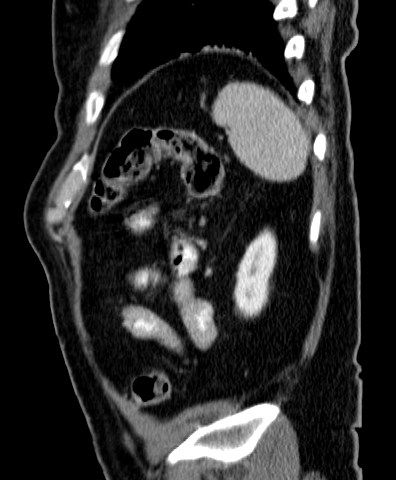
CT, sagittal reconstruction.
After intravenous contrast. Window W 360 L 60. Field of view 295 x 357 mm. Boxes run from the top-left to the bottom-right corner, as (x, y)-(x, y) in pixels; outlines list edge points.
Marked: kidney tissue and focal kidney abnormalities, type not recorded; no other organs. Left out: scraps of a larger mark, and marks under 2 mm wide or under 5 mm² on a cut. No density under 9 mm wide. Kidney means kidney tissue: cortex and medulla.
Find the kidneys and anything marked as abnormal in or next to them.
Left kidney tissue: outline (263, 232) (271, 232) (275, 236) (277, 245) (276, 264) (274, 267) (274, 271) (271, 275) (270, 281) (270, 293) (268, 296) (266, 306) (263, 310) (252, 318) (245, 318) (242, 314) (240, 314) (236, 306) (236, 275) (240, 262) (247, 248).
No lesion is recorded in the left kidney on this cut.